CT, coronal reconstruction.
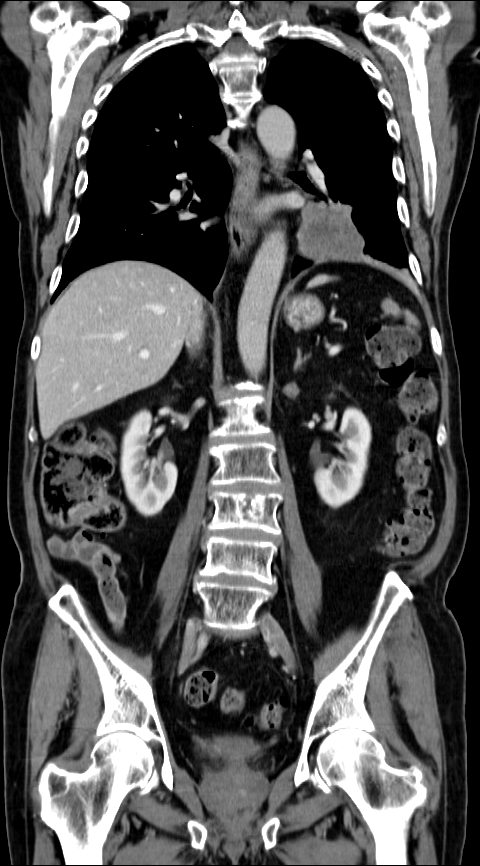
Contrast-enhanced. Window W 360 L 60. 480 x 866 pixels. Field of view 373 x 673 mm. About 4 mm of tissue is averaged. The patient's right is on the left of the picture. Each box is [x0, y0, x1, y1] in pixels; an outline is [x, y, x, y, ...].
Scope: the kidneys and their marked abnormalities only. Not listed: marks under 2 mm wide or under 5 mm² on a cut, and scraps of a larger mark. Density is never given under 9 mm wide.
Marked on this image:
Right kidney tissue: outline [140, 410, 147, 410, 152, 416, 146, 448, 146, 455, 148, 458, 148, 463, 143, 470, 144, 474, 148, 477, 149, 480, 150, 480, 151, 477, 167, 463, 175, 465, 177, 468, 176, 486, 171, 498, 163, 508, 153, 516, 143, 516, 130, 501, 126, 493, 125, 484, 120, 472, 122, 442, 126, 431, 131, 423, 132, 418]. Left kidney tissue: outline [348, 408, 355, 408, 361, 411, 370, 423, 370, 448, 367, 460, 367, 469, 363, 476, 362, 486, 354, 498, 335, 509, 327, 505, 321, 497, 316, 486, 315, 476, 319, 468, 338, 469, 341, 468, 345, 463, 347, 454, 347, 444, 344, 437, 340, 434, 339, 429, 342, 422, 343, 413].
No focal abnormality is marked in either kidney on this image.